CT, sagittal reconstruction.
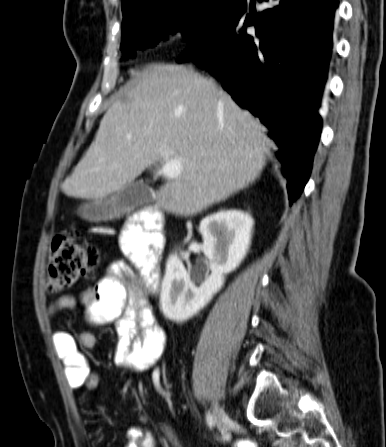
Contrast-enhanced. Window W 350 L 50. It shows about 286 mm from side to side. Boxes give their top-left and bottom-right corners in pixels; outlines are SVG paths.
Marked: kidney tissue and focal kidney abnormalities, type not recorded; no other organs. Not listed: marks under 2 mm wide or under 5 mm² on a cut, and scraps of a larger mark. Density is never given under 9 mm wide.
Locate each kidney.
The right renal parenchyma is at x1=158 y1=204 x2=256 y2=322.
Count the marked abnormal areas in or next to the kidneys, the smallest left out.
None.
No focal abnormality is recorded in the right kidney on this cut.